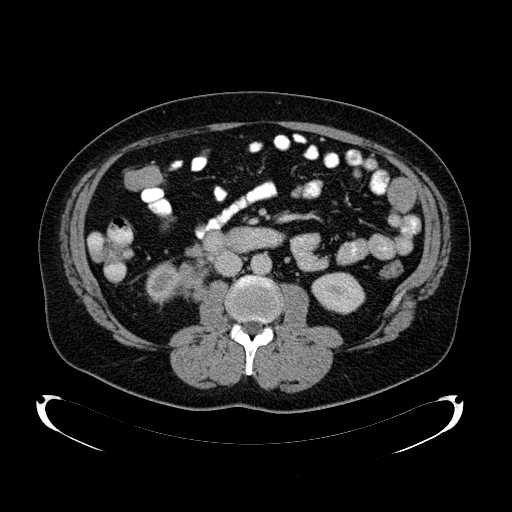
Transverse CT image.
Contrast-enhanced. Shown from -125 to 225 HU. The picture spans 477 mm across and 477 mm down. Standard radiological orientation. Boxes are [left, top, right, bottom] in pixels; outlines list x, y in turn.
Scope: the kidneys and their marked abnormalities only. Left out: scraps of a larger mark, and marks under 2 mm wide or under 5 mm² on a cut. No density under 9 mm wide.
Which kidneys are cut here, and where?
Right kidney tissue: outline [166, 263, 181, 269, 180, 274, 182, 278, 181, 279, 182, 283, 185, 288, 184, 290, 187, 294, 180, 292, 170, 300, 162, 303, 154, 301, 148, 293, 147, 280, 153, 269], cut through its lower pole. The left renal parenchyma is at [311, 272, 366, 315], cut through its lower pole.
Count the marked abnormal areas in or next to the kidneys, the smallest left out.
One.
- Lesion of the right kidney, medial part, 35 x 20 mm, outline [186, 263, 191, 263, 194, 265, 198, 271, 202, 274, 202, 277, 204, 278, 204, 282, 202, 283, 204, 286, 198, 291, 202, 293, 203, 296, 199, 299, 194, 298, 193, 294, 191, 292, 187, 292, 182, 284, 181, 278, 182, 277, 180, 275, 182, 270, 180, 268, 182, 268, 183, 268, 181, 266, 183, 266]; attenuation near 55 HU, close to the kidney tissue beside it (about 55 HU).
No lesion is recorded in the left kidney on this cut.